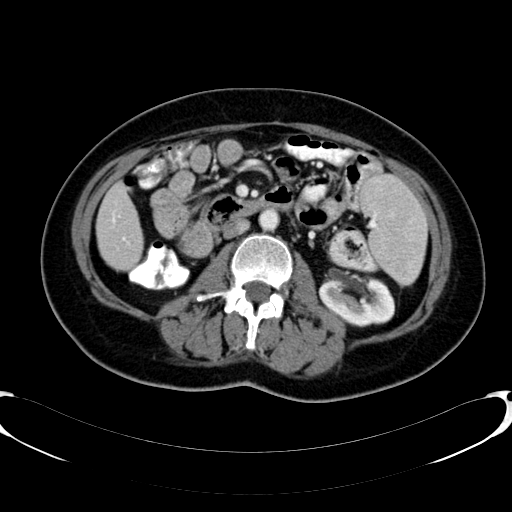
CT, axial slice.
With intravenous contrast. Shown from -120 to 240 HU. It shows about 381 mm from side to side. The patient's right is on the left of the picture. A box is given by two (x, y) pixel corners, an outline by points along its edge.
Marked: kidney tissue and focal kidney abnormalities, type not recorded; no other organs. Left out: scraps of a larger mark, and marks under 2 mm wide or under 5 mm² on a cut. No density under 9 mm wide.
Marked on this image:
The right kidney is not seen on this cut. Left kidney (316, 278)-(397, 328), cut through its mid portion.
No focal abnormality is marked in the left kidney on this image.